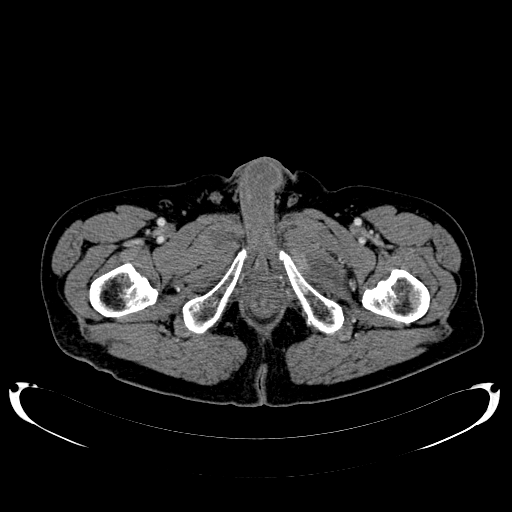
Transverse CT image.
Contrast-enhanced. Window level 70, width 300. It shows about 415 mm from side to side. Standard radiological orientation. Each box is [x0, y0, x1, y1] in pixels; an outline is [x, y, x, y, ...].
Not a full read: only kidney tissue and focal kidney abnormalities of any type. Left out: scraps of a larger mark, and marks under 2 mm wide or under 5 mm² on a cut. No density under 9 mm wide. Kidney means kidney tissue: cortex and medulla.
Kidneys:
This slice is roughly 24 cm below the level of the kidneys and shows no kidney.